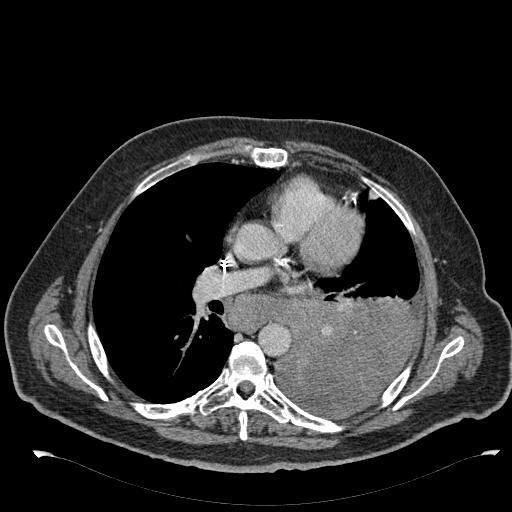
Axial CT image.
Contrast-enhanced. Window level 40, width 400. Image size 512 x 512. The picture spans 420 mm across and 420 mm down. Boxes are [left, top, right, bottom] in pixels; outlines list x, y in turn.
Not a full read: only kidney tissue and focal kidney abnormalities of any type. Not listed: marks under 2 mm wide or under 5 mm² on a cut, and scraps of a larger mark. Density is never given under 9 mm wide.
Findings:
This slice is about 15 cm above the level of the kidneys and shows no kidney.